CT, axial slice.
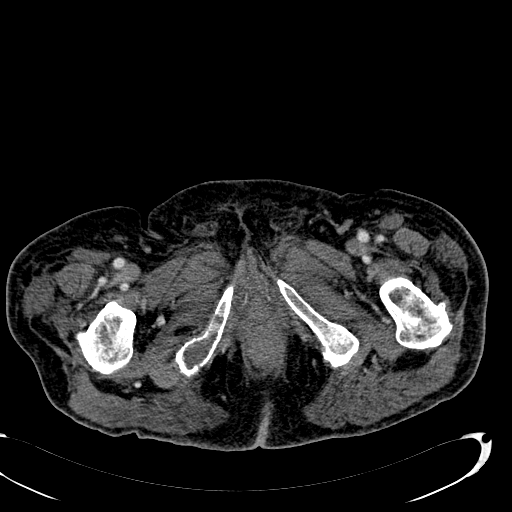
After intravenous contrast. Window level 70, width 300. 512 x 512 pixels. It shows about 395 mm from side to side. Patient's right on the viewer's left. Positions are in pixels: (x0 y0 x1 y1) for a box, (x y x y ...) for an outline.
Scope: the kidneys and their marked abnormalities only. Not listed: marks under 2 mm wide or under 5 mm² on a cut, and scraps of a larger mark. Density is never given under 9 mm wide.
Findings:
No kidney is on this slice, which lies roughly 17 cm below the level of the kidneys.